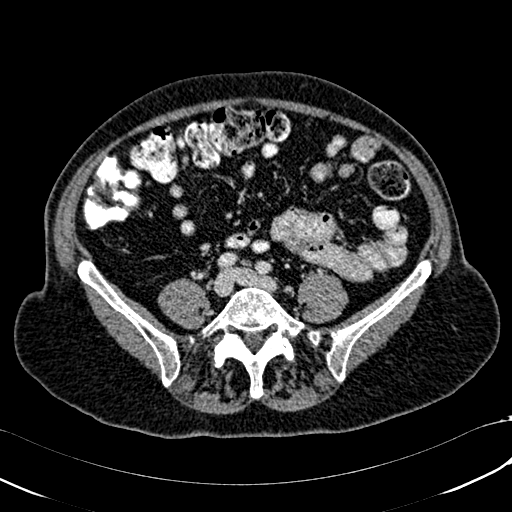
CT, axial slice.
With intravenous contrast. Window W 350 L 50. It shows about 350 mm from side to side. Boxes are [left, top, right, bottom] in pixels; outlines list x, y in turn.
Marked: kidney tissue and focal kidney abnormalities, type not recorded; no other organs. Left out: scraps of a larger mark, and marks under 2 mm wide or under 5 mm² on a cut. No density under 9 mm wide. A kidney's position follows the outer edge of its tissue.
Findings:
This slice is roughly 3 cm below the level of the kidneys and shows no kidney.